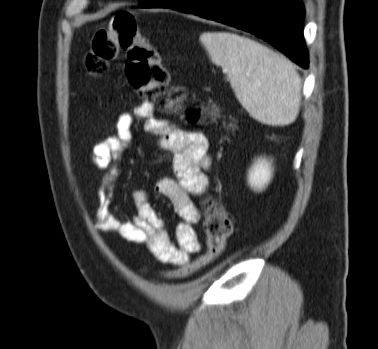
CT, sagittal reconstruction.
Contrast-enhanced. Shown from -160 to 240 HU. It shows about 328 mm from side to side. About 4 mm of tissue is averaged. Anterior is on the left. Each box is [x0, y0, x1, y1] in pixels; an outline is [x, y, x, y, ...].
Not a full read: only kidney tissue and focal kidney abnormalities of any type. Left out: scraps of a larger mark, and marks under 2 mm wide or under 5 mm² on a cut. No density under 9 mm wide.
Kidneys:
Left kidney tissue: [246, 157, 275, 192].
The left kidney shows no marked lesion here.